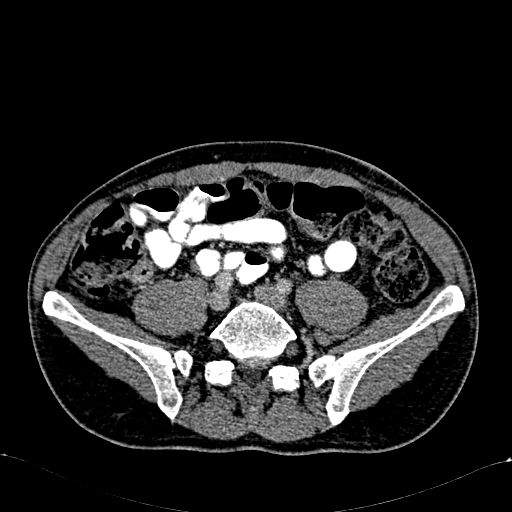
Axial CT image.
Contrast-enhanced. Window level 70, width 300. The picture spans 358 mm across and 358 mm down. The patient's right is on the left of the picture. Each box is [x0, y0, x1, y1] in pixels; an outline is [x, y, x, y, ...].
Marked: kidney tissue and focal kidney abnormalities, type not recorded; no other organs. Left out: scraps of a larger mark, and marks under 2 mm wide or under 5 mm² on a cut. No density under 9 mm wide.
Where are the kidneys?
This slice is about 4 cm below the level of the kidney and shows no kidney.
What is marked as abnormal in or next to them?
None.